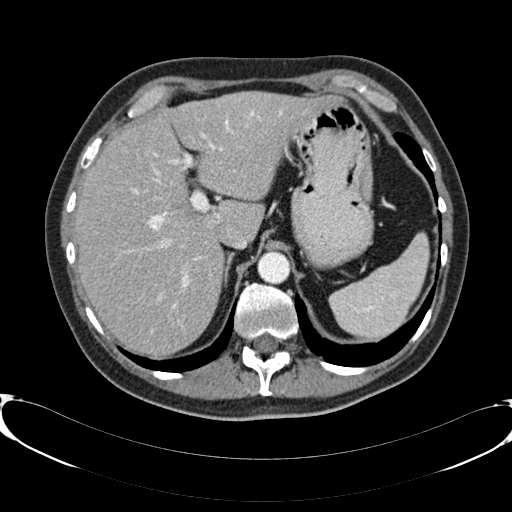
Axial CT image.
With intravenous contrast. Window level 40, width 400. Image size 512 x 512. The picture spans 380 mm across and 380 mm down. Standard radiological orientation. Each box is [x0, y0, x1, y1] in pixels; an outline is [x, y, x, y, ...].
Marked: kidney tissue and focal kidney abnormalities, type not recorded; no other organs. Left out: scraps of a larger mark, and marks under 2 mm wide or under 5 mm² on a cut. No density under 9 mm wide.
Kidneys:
The slice lies above the level of the kidneys, by roughly 3 cm; no kidney tissue is cut.